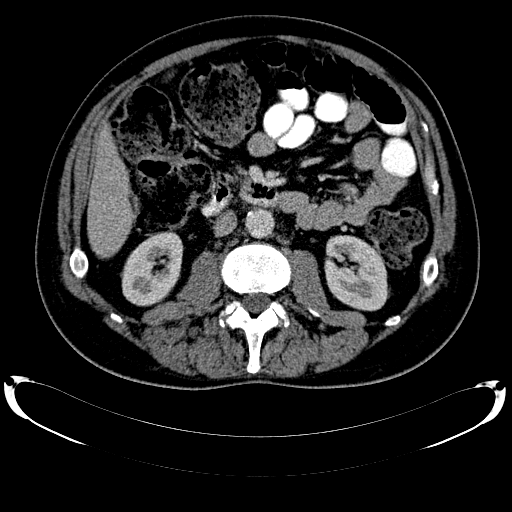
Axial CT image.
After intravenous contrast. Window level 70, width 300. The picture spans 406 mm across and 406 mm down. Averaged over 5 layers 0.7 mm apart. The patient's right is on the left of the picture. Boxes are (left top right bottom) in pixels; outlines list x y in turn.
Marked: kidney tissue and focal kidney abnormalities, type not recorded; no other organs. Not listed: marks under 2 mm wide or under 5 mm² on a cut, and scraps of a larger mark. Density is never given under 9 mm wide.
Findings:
Right kidney (120 231 184 308). The left renal parenchyma is at (322 233 390 313).
No focal abnormality is marked in either kidney on this image.